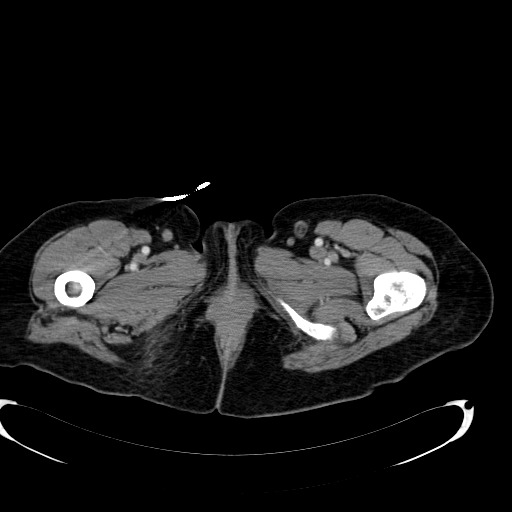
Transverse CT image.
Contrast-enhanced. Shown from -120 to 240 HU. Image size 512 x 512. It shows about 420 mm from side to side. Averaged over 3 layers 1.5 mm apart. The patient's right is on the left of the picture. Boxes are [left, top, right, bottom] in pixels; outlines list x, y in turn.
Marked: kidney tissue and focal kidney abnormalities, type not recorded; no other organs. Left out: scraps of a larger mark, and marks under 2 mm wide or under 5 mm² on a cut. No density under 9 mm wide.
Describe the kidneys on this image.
No kidney is on this slice, which lies about 25 cm below the level of the kidneys.